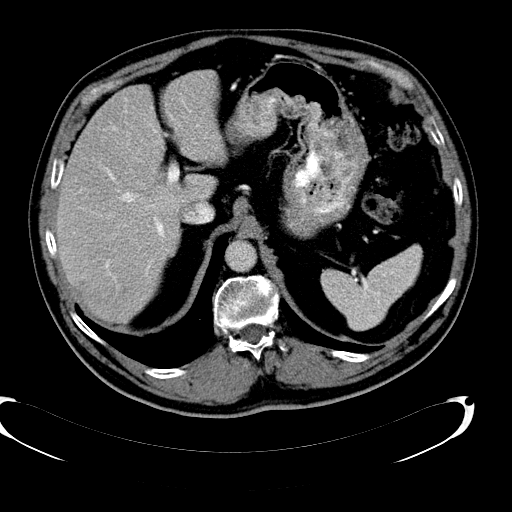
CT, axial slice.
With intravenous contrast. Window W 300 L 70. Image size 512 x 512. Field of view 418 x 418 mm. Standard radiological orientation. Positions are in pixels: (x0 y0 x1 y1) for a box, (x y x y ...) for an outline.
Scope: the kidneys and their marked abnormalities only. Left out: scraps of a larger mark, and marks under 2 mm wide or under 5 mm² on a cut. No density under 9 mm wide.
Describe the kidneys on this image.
The slice lies above the level of the kidneys, by roughly 3 cm; no kidney tissue is cut.